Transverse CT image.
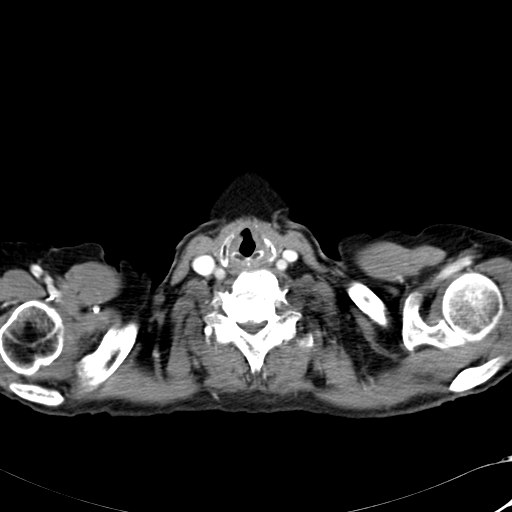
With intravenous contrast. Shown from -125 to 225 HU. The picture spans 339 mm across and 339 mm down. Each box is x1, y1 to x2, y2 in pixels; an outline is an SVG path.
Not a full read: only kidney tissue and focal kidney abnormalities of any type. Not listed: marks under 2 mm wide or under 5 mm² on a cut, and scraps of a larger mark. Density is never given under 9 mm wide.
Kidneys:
No kidney is on this slice, which lies roughly 28 cm above the level of the kidney.